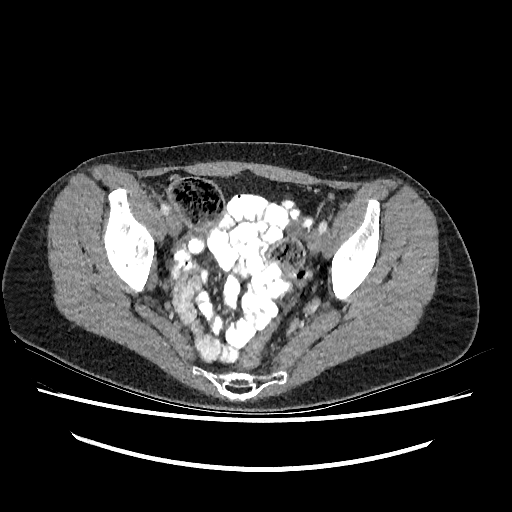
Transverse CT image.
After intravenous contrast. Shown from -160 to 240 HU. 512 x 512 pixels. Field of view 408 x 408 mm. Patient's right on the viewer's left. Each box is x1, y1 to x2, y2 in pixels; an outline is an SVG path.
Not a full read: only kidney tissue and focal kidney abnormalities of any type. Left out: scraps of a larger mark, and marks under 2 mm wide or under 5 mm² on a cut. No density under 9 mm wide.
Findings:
The slice lies below the level of the kidneys, by roughly 15 cm; no kidney tissue is cut.